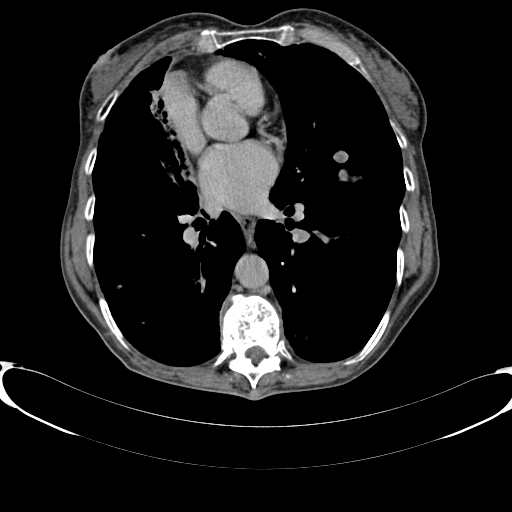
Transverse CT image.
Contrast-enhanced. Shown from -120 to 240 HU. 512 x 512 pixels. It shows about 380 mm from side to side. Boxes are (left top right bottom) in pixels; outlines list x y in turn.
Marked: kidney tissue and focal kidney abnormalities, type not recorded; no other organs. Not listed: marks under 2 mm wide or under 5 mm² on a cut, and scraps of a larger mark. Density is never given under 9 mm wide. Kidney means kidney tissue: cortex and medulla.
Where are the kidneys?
This slice is about 7 cm above the level of the kidneys and shows no kidney.
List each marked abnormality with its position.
None.